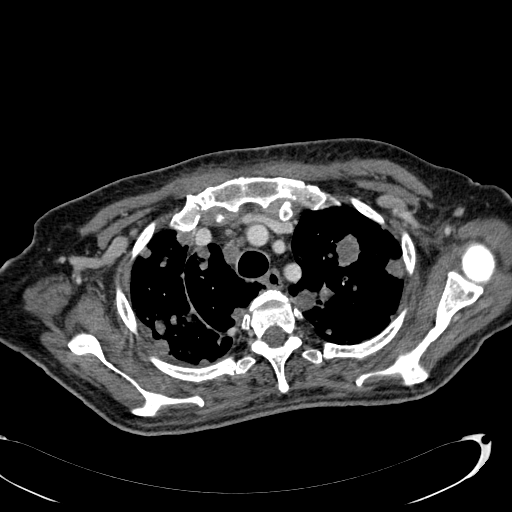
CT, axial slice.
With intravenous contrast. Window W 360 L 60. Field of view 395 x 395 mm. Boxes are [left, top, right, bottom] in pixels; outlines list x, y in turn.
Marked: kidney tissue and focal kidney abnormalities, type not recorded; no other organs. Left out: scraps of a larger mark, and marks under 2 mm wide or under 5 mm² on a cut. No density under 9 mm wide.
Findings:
No kidney is on this slice, which lies about 21 cm above the level of the kidneys.